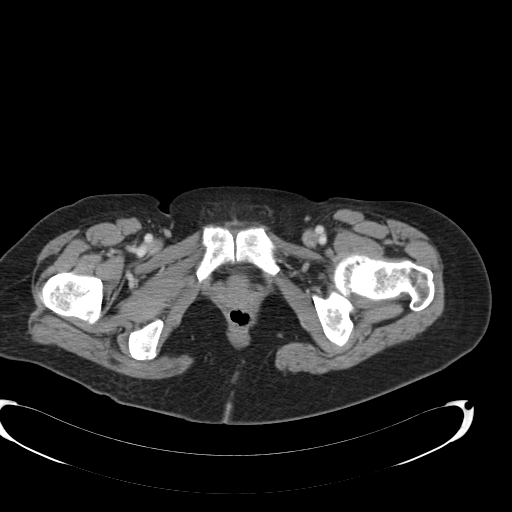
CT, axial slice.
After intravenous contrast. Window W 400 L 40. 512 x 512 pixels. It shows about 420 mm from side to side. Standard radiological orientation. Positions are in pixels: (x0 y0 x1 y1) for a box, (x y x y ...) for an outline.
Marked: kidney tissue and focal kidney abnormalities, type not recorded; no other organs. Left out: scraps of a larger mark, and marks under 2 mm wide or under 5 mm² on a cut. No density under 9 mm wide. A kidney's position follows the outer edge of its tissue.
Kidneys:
This slice is about 21 cm below the level of the kidneys and shows no kidney.